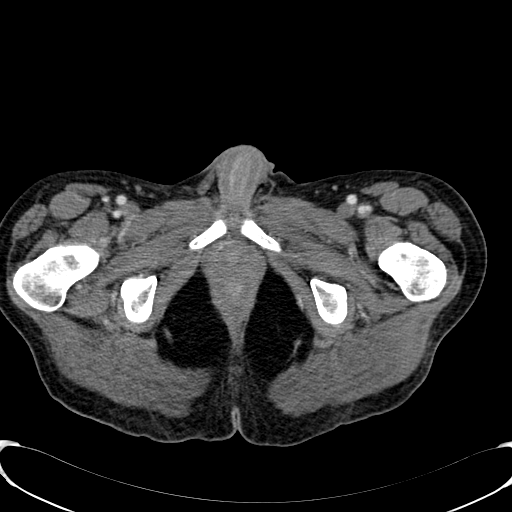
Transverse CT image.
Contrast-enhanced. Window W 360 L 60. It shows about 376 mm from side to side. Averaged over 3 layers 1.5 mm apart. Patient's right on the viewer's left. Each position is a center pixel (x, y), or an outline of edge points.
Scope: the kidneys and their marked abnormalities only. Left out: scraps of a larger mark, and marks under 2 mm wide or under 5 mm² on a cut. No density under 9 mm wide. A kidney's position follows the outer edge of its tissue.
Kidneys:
No kidney is on this slice, which lies about 20 cm below the level of the kidneys.